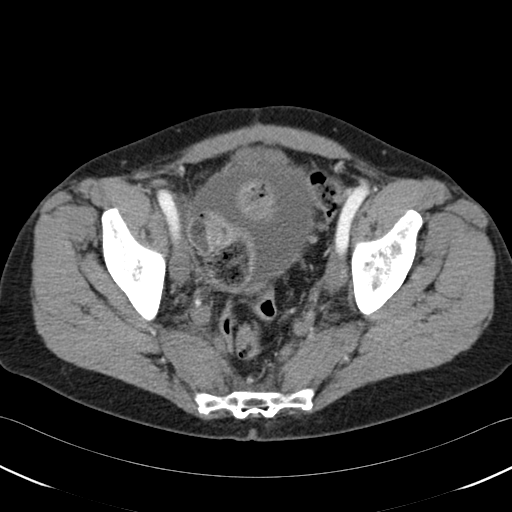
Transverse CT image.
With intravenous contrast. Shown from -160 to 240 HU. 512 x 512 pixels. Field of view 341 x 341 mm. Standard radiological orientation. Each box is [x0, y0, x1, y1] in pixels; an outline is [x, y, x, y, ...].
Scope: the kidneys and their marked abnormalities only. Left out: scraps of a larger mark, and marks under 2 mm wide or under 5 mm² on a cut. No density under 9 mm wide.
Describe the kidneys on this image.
The slice lies below the level of the kidneys, by roughly 14 cm; no kidney tissue is cut.